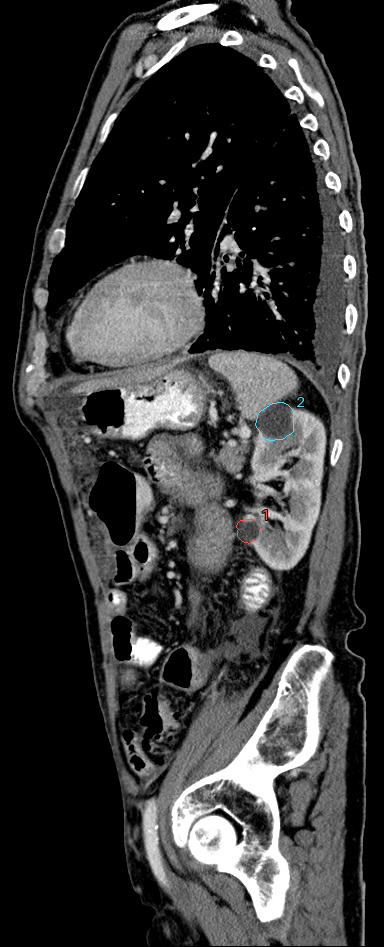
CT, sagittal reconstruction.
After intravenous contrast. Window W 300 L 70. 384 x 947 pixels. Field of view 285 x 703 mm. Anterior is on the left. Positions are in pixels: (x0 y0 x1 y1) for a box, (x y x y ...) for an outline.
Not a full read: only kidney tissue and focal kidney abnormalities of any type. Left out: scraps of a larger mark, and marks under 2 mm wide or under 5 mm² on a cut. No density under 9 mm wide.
Left kidney tissue: in two parts, outline (290 406 316 417 327 432 321 488 322 502 320 505 319 516 313 528 311 540 305 554 299 563 289 571 276 572 271 569 260 558 250 542 258 535 257 534 259 529 256 526 256 524 252 521 241 521 243 516 252 515 258 512 261 514 271 516 280 515 289 508 289 497 284 493 286 476 283 474 278 474 265 482 258 482 253 478 253 471 251 469 250 459 254 452 254 441 257 428 261 430 261 434 267 438 281 438 292 430 292 412 290 410) and (253 489 270 506).
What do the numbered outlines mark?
1. The left kidney has a focal abnormality of 17 mm, anterior lower pole, average density 5 HU, close to water in density.
2. Focal abnormality of the left kidney, anterior upper pole, 29 mm, attenuation near 10 HU, close to water in density, lower than the kidney tissue beside it (about 75 HU).